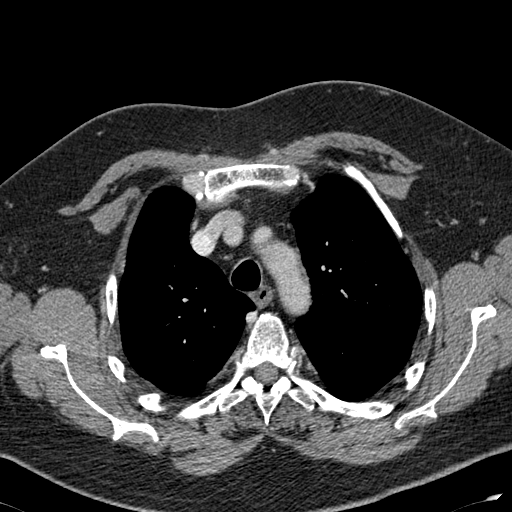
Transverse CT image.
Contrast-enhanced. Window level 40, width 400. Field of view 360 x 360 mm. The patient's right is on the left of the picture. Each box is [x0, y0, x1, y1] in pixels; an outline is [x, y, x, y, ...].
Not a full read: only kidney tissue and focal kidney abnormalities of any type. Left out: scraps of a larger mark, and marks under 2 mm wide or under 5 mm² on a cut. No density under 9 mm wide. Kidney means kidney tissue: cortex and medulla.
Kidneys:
No kidney is on this slice, which lies roughly 21 cm above the level of the kidneys.